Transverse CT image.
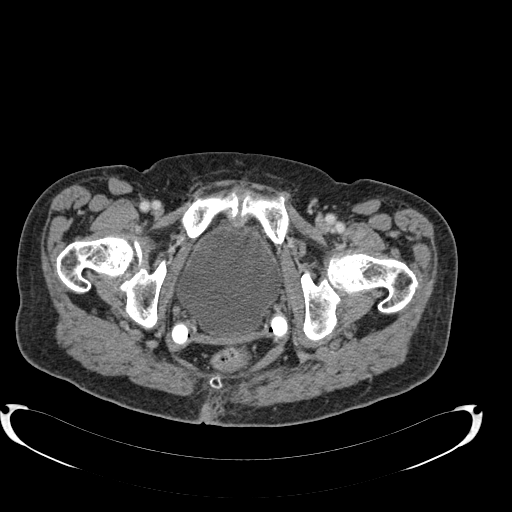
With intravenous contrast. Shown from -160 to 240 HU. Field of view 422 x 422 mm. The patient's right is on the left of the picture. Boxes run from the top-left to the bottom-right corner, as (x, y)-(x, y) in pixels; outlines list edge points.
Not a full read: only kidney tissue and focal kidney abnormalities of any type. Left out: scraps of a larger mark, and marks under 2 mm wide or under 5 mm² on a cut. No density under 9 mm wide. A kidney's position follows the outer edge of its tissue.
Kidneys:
The slice lies below the level of the kidneys, by roughly 20 cm; no kidney tissue is cut.